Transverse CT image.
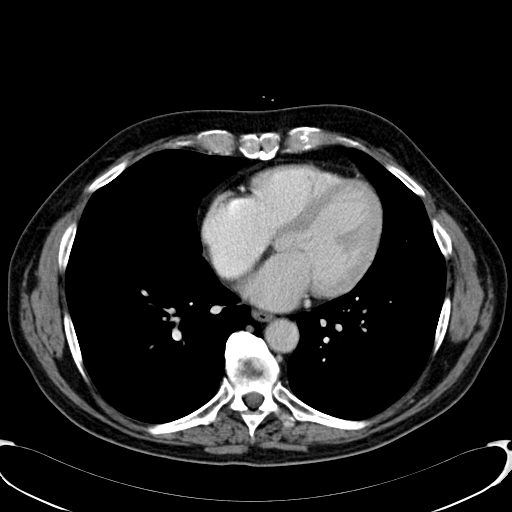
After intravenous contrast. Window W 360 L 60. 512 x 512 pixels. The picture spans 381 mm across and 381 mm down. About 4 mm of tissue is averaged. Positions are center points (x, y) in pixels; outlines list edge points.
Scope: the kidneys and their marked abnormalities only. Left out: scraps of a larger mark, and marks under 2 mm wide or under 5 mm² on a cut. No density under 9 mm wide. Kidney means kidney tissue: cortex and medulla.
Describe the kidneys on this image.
No kidney is on this slice, which lies roughly 12 cm above the level of the kidneys.